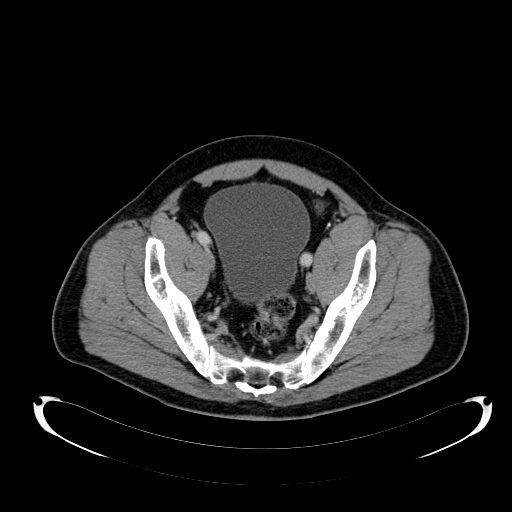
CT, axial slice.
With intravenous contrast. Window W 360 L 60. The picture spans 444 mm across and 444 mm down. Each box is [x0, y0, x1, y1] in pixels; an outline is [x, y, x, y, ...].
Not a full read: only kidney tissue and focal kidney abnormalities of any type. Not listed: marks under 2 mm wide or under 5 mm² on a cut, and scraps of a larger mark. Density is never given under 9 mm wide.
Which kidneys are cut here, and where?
This slice is roughly 11 cm below the level of the kidneys and shows no kidney.
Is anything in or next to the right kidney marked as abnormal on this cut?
No.
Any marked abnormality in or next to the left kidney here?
No.